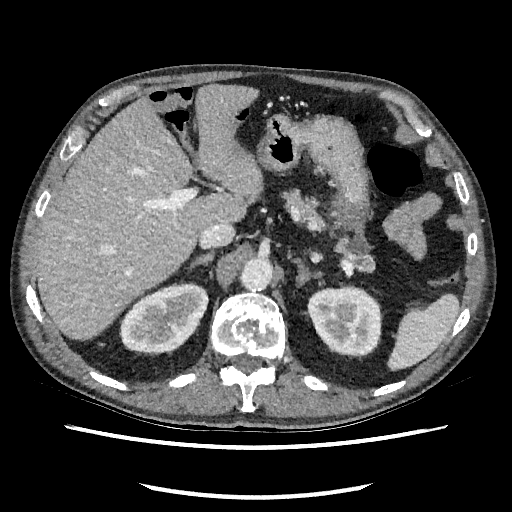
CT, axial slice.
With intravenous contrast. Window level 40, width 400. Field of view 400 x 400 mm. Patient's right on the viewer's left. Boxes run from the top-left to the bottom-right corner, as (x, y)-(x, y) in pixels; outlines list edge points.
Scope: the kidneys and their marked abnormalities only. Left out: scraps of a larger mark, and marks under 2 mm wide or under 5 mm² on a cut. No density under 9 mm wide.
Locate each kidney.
Right kidney (120, 282)-(211, 354), cut through its upper third. The left renal parenchyma is at (306, 286)-(382, 358); the slice crosses its upper third.
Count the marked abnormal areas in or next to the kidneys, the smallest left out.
None.
No focal lesion is recorded in either kidney on this cut.